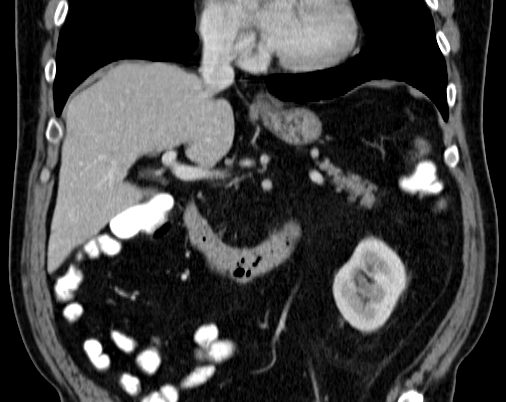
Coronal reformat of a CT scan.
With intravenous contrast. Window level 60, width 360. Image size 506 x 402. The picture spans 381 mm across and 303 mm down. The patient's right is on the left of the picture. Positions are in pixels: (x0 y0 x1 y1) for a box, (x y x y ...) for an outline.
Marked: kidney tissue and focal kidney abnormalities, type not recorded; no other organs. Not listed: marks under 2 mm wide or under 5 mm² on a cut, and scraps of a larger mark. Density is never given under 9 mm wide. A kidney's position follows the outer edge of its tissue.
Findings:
The right kidney is not seen on this cut. The left renal parenchyma is at (331 235 409 336).
No focal abnormality is marked in the left kidney on this image.